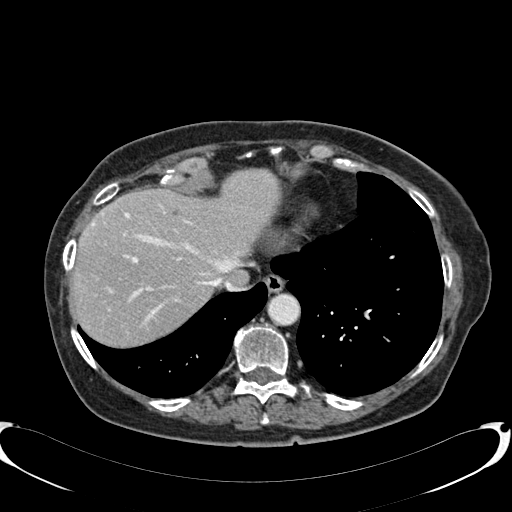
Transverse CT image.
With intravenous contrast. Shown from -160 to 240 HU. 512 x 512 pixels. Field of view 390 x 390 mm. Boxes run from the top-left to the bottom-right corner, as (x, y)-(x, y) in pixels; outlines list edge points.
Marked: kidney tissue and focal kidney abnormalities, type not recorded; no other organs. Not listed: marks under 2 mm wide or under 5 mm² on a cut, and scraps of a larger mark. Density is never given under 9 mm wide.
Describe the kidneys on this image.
This slice is roughly 6 cm above the level of the kidney and shows no kidney.